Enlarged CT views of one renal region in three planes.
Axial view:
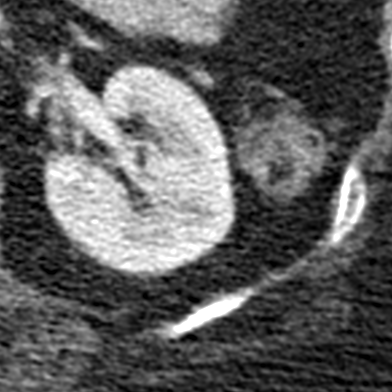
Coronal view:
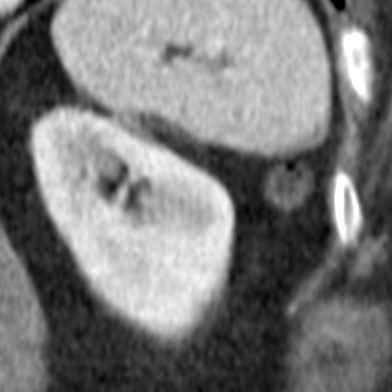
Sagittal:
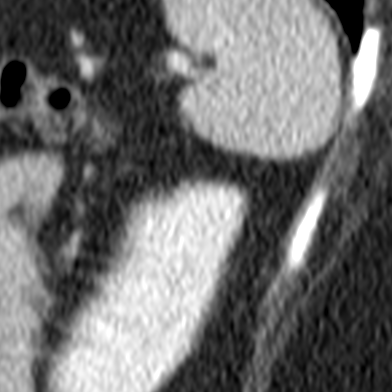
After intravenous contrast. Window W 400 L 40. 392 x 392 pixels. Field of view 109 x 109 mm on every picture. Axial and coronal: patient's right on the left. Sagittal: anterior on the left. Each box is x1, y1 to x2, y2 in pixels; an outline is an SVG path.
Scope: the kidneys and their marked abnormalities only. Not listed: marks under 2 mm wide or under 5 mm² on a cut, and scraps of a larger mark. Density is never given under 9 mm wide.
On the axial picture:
Left kidney tissue: outline M126 67H151L154 70H162L167 78H172L178 81L181 86L191 89L205 103L206 109L213 113L216 127L224 135V143L227 146L230 192L235 194V222L230 225L229 233L207 255L188 261L185 266L167 271H123L105 266L102 261L88 255L86 250H83L74 239L63 232L58 225V220L50 212L47 203V162L53 153H70L73 156H81L84 161L97 167L102 174L108 175L113 182L119 183L125 189V194L130 197V202L135 207H141L146 203L141 178L144 174V143L147 135L151 133L144 128V124L139 118H115L109 109L108 103L104 102L103 99L104 92L109 89V81L114 74Z.
The left kidney shows no marked focal lesion here.
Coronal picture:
Left kidney tissue: outline M61 106H76L83 111L96 113L110 122L119 123L129 132L141 134L151 143L162 145L170 154L181 157L188 164L197 166L207 175L213 177L227 194L230 206L235 212V229L226 279L223 288L215 299L200 318L184 333H155L132 322L112 308L101 298L82 274L76 258L61 239L41 197L36 167L31 153V135L36 125L49 112L55 111Z.
No focal lesion is recorded in the left kidney on this cut.
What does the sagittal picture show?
Left kidney tissue: outline M193 186L233 188L245 200V217L241 223L237 239L229 252L223 276L209 304L204 322L197 332L188 353L154 391H55L54 374L58 357L69 340L73 328L89 308L90 303L105 286L107 279L126 260L134 220L146 208L173 196L183 188Z.
No focal lesion is recorded in the left kidney on this cut.